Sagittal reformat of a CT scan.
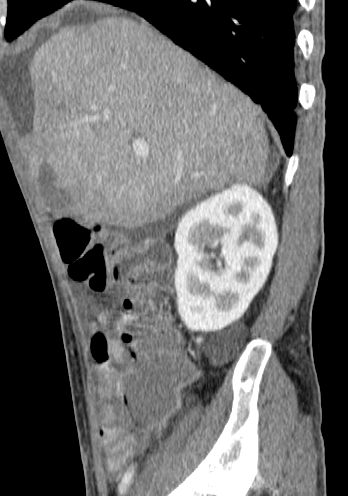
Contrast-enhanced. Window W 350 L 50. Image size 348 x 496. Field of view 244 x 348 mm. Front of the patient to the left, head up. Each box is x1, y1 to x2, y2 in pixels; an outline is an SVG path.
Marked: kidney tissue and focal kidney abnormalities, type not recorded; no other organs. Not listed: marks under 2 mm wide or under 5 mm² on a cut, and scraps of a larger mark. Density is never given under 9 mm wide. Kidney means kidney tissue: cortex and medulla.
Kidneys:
Right kidney tissue: outline M232 184H248L255 192L259 193L263 197L264 200L270 205L271 210L273 212L278 231V244L276 252L273 254V260L270 266V273L267 276L264 286L261 288L259 293L253 298L246 312L236 321L229 325H226L221 329H189L180 316L179 307L177 305L176 267L179 256L177 254L176 245L174 243L176 238L177 227L187 210H189L194 205L203 201L204 199L214 193H218L224 188H228Z.
No focal abnormality is marked in the right kidney on this image.